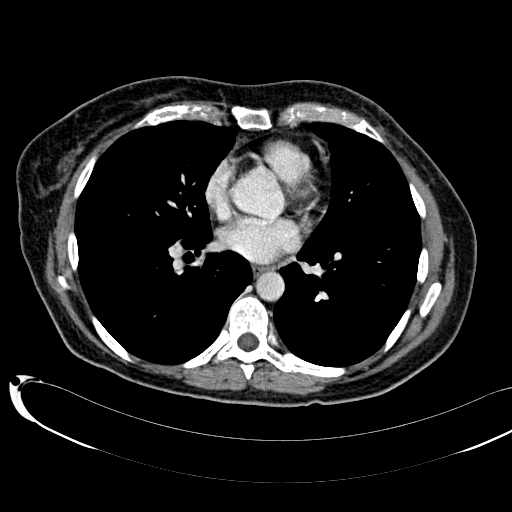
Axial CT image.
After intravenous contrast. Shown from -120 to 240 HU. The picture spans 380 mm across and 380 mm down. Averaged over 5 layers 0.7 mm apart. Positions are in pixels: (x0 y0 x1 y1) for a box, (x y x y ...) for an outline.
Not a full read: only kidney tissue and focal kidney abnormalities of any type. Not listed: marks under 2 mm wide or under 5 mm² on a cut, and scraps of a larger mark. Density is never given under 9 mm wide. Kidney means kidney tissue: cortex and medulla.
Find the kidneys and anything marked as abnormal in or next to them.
No kidney is on this slice, which lies about 10 cm above the level of the kidneys.